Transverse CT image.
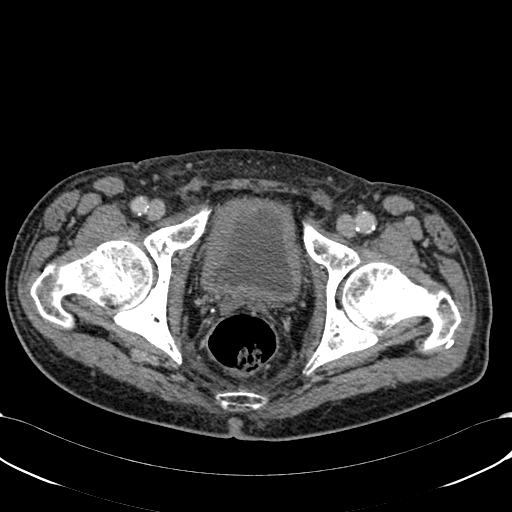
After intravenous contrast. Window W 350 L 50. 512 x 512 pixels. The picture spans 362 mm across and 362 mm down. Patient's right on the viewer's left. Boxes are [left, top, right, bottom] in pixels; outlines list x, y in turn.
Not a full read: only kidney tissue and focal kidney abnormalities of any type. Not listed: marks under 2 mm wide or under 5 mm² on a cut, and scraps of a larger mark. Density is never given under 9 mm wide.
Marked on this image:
This slice is roughly 16 cm below the level of the kidneys and shows no kidney.